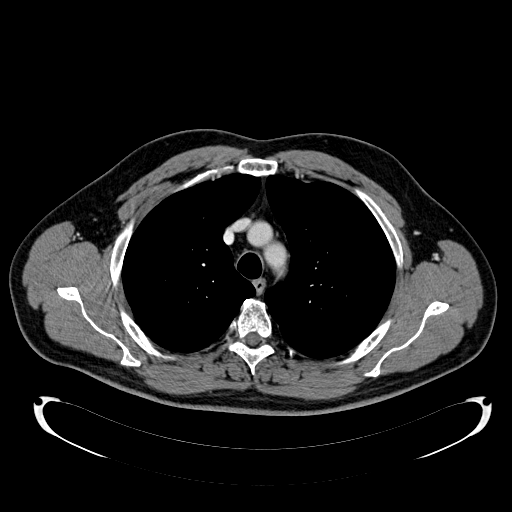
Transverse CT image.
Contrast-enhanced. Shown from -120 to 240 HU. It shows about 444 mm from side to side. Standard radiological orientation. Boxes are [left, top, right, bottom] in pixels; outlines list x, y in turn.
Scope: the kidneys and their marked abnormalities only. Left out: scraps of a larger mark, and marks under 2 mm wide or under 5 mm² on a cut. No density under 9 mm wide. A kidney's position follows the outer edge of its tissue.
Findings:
No kidney is on this slice, which lies about 23 cm above the level of the kidneys.